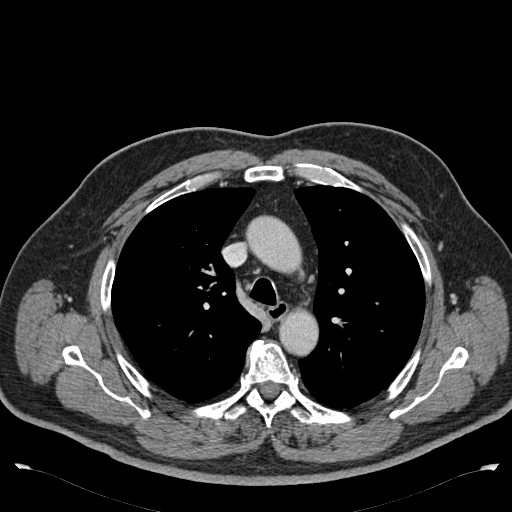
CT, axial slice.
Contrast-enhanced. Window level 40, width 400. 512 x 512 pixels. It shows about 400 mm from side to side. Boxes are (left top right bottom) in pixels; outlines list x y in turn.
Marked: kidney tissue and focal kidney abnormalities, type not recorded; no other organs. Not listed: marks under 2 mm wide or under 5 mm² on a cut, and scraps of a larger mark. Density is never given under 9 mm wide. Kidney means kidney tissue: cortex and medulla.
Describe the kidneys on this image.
The slice lies above the level of the kidneys, by roughly 18 cm; no kidney tissue is cut.